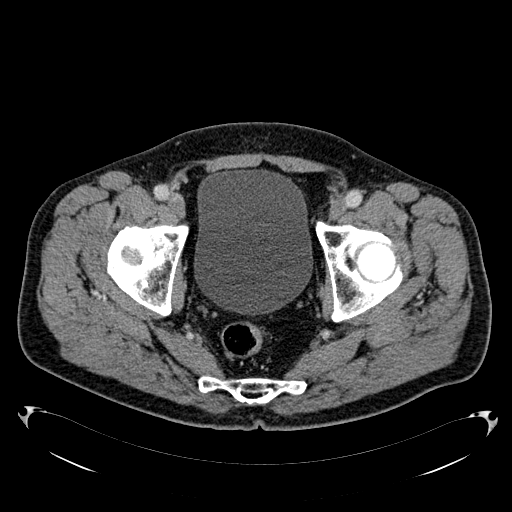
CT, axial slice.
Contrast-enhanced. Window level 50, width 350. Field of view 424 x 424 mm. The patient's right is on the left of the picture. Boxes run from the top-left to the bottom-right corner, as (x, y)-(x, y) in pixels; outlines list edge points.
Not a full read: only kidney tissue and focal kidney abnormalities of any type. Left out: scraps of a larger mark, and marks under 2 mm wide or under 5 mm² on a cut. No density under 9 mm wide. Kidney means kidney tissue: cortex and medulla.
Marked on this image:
No kidney is on this slice, which lies about 15 cm below the level of the kidney.